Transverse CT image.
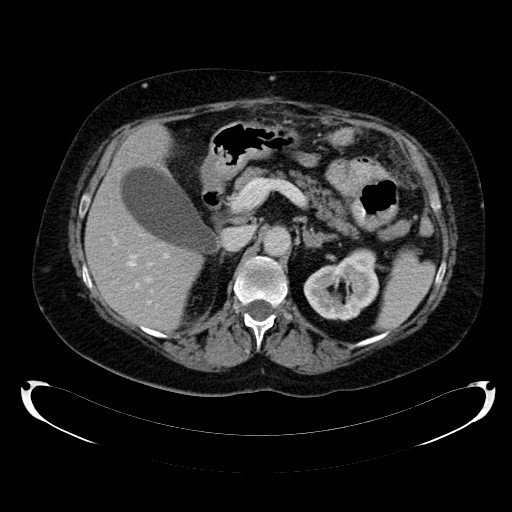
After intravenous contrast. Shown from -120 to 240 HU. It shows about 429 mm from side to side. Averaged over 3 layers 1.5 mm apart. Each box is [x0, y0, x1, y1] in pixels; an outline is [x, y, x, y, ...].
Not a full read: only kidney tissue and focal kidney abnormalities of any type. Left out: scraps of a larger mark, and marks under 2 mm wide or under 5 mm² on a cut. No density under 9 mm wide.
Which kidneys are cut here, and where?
The right renal fossa holds no kidney. Left kidney [302, 247, 380, 323], at the level of its upper pole.
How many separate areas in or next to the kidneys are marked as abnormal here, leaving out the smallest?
None to list on this cut.